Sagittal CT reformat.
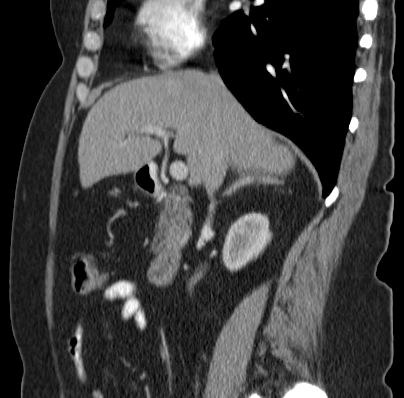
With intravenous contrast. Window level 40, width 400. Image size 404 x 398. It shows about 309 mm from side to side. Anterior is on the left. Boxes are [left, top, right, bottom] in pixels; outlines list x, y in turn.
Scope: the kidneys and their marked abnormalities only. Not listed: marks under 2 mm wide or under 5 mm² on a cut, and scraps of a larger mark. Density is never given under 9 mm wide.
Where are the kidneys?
The right renal parenchyma is at [220, 210, 273, 273].
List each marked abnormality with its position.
The right kidney shows no marked lesion here.